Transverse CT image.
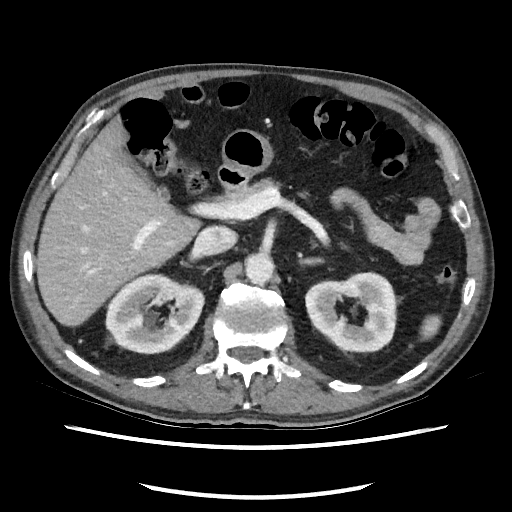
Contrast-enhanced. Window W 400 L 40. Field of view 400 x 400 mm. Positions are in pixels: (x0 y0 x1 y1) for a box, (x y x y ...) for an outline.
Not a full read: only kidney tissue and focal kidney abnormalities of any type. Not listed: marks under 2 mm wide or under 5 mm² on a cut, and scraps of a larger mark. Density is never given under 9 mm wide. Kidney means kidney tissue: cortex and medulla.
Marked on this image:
Right kidney tissue: outline (146 275 163 275 166 278 172 280 173 282 192 285 193 287 200 289 204 294 205 299 201 314 198 317 196 324 192 327 192 329 175 346 155 354 134 352 132 350 125 349 119 346 115 342 113 335 106 326 106 316 108 315 109 305 116 294 121 291 125 285 131 283 133 280 141 278 142 276). Left kidney tissue: outline (361 273 378 274 387 279 389 283 392 285 394 297 396 298 396 328 394 329 393 337 390 340 390 342 387 346 381 348 379 351 343 351 312 324 307 312 306 294 310 290 312 285 325 282 328 280 343 281 350 278 352 275).
No focal abnormality is marked in the right kidney on this image.